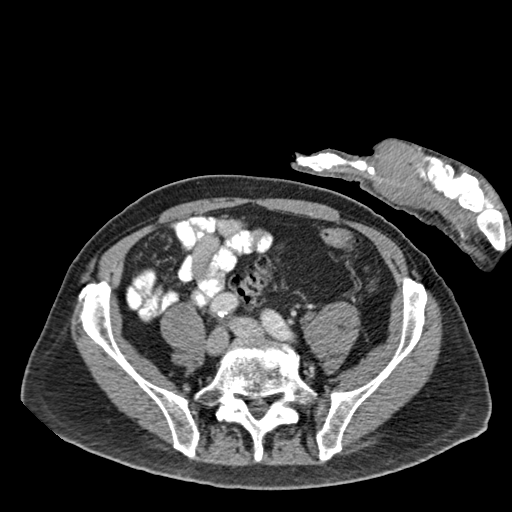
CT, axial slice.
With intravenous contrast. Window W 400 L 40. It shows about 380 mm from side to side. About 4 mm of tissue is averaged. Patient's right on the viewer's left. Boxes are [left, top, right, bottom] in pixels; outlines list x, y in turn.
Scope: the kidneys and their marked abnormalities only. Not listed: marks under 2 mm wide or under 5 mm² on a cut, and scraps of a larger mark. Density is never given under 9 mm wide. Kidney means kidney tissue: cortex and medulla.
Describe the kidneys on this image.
The slice lies below the level of the kidney, by roughly 5 cm; no kidney tissue is cut.